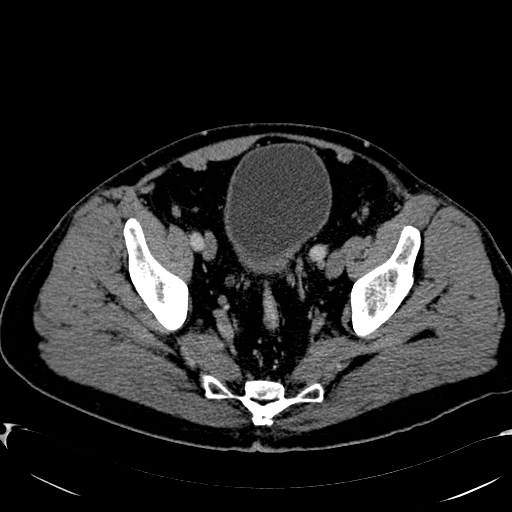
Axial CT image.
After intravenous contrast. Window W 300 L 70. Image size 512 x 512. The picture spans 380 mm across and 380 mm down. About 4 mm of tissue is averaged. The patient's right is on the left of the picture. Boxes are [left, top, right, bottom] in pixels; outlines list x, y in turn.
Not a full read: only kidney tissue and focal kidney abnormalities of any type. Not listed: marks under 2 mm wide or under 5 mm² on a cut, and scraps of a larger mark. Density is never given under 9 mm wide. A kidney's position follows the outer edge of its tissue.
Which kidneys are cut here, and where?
This slice is roughly 14 cm below the level of the kidney and shows no kidney.
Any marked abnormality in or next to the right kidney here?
No.
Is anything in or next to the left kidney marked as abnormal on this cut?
No.